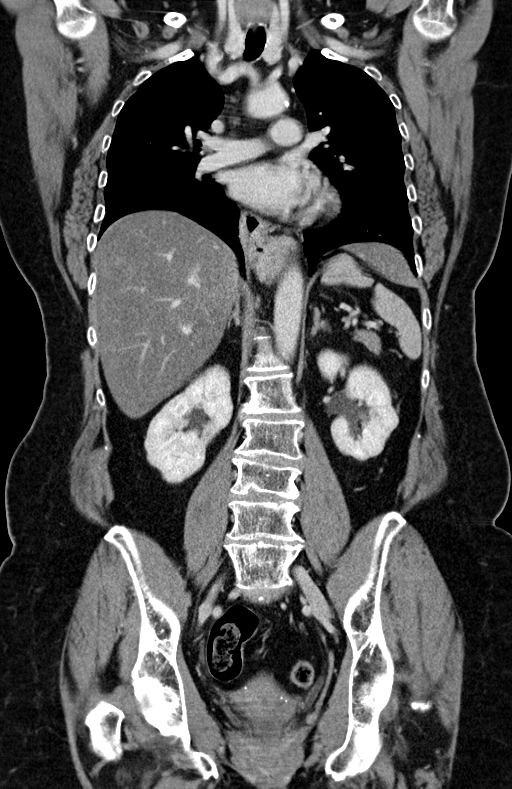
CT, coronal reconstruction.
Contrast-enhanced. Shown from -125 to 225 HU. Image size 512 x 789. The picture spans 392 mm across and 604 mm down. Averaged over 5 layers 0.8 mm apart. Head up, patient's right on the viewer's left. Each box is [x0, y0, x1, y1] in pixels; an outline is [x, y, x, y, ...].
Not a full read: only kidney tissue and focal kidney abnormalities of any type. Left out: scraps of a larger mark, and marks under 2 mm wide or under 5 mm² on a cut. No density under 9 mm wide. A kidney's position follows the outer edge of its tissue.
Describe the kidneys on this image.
Right kidney tissue: [144, 365, 235, 484]. Left kidney tissue: in two parts, outline [326, 351, 331, 351, 335, 354, 342, 356, 345, 361, 345, 364, 332, 377, 325, 376, 322, 373, 319, 366, 320, 356] and outline [357, 366, 369, 366, 377, 372, 389, 390, 391, 405, 394, 407, 396, 414, 399, 417, 399, 422, 396, 427, 391, 431, 387, 442, 380, 453, 375, 457, 369, 458, 364, 461, 357, 460, 353, 457, 344, 454, 336, 446, 332, 435, 333, 422, 338, 417, 343, 417, 346, 419, 348, 430, 355, 438, 359, 437, 364, 430, 361, 417, 369, 411, 368, 407, 363, 402, 354, 397, 348, 389, 350, 372].
No focal abnormality is marked in either kidney on this image.